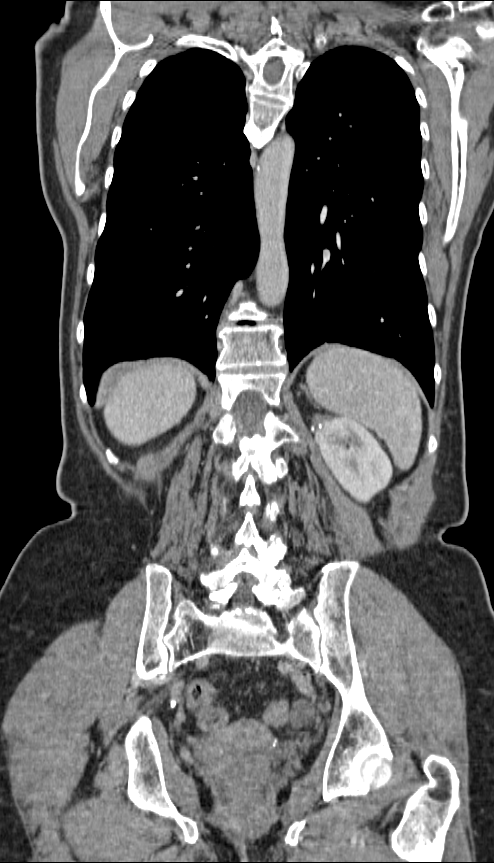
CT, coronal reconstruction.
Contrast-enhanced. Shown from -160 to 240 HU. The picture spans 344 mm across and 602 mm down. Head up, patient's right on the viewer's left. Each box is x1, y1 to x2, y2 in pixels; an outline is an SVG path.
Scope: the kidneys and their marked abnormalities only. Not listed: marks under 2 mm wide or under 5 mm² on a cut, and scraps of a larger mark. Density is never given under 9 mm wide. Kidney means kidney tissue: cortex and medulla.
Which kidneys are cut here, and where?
The right kidney is not seen on this cut. The left renal parenchyma is at x1=314 y1=415 x2=395 y2=505.
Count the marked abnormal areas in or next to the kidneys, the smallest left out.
None.
The left kidney shows no marked focal lesion here.